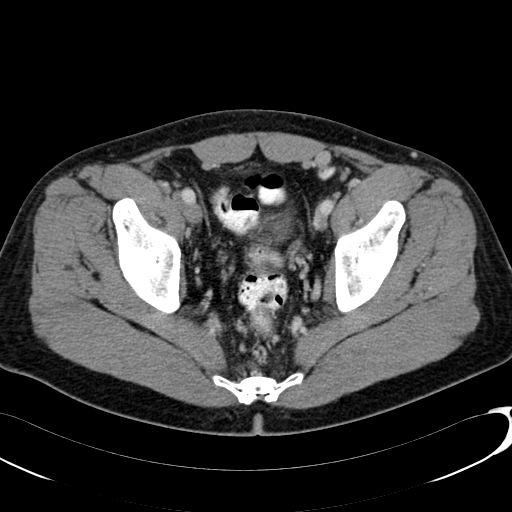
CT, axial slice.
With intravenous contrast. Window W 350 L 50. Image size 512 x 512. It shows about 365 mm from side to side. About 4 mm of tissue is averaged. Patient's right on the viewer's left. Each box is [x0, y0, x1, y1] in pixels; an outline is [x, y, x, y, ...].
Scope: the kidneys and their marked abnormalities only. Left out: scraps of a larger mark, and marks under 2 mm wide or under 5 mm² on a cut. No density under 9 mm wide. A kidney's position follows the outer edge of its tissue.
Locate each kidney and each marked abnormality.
This slice is roughly 16 cm below the level of the kidneys and shows no kidney.